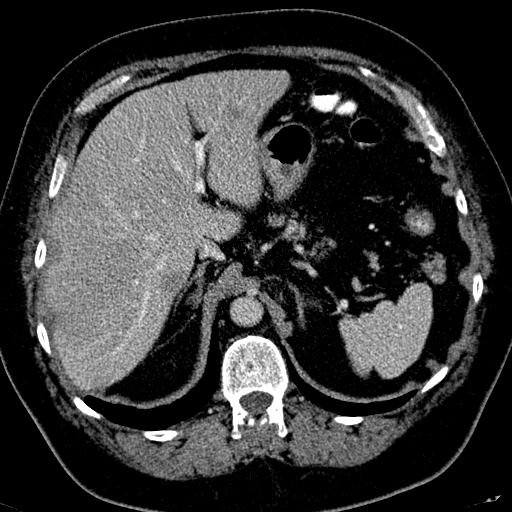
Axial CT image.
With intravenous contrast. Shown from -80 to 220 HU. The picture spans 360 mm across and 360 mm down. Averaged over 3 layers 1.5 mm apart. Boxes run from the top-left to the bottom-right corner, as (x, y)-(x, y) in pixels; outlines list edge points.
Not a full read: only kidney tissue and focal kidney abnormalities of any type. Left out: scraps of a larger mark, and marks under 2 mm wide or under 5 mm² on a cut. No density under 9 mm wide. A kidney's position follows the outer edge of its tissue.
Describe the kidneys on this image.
The slice lies above the level of the kidneys, by less than 3 cm; no kidney tissue is cut.